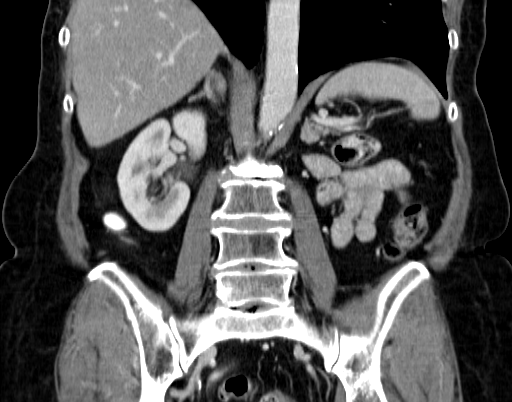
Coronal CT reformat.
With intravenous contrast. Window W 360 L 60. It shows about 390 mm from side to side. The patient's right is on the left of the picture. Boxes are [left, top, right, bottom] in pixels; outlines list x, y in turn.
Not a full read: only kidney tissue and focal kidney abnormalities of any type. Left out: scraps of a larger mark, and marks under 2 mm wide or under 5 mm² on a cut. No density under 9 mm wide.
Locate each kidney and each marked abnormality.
Right kidney tissue: in two parts, outline [159, 119, 166, 120, 172, 126, 169, 136, 169, 151, 161, 155, 153, 165, 155, 173, 150, 177, 148, 181, 147, 194, 156, 202, 158, 202, 165, 196, 173, 184, 185, 183, 189, 188, 189, 199, 185, 207, 185, 210, 181, 214, 176, 223, 169, 230, 163, 232, 155, 232, 146, 230, 140, 226, 126, 209, 122, 201, 118, 185, 118, 171, 123, 157, 131, 143, 144, 128] and outline [183, 112, 196, 112, 200, 114, 203, 117, 203, 120, 205, 123, 205, 145, 201, 155, 198, 157, 194, 157, 192, 155, 190, 149, 186, 144, 186, 141, 181, 140, 173, 128, 173, 120, 177, 115]. The left renal fossa holds no kidney.